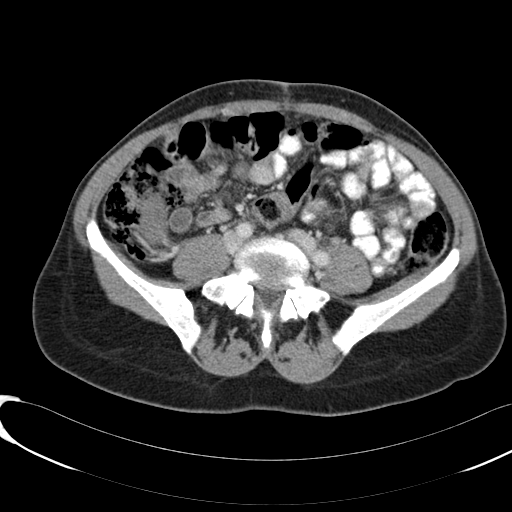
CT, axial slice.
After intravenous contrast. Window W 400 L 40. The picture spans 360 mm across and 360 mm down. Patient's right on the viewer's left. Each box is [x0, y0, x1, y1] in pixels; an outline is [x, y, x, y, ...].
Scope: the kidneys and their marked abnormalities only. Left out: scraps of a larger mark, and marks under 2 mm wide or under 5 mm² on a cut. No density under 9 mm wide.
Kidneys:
No kidney is on this slice, which lies about 4 cm below the level of the kidneys.